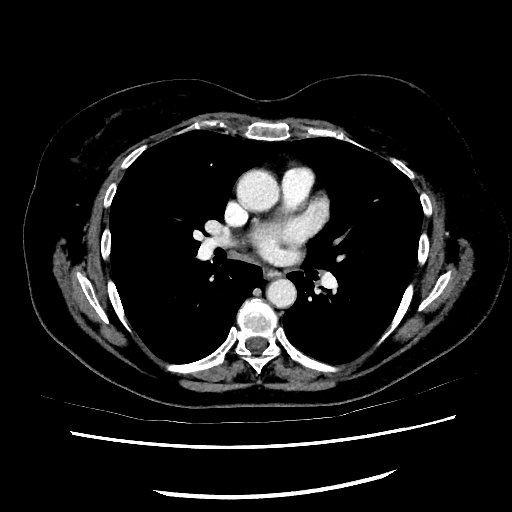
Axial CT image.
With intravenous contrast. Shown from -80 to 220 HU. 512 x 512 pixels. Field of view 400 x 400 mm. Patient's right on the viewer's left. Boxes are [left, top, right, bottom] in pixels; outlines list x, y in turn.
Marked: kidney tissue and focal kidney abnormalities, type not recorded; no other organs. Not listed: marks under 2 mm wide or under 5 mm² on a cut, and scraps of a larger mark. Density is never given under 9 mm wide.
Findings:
The slice lies above the level of the kidneys, by about 11 cm; no kidney tissue is cut.